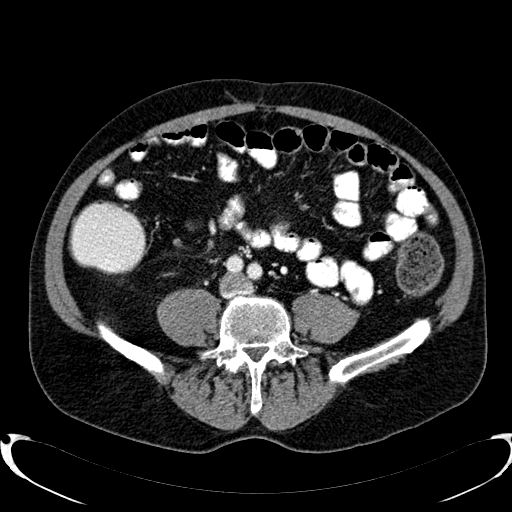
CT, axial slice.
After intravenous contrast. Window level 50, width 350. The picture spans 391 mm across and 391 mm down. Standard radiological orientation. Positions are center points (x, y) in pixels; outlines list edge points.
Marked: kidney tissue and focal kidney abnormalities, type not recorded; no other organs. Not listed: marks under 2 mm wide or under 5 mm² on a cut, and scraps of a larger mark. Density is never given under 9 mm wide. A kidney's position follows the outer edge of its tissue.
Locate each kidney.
No kidney is on this slice, which lies less than 3 cm below the level of the kidney.
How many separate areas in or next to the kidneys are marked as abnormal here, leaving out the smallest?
None.